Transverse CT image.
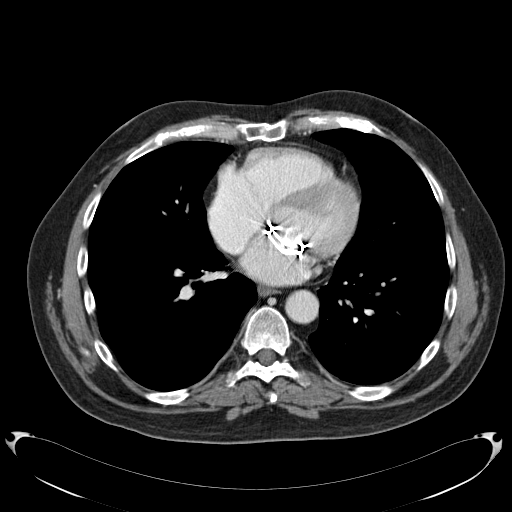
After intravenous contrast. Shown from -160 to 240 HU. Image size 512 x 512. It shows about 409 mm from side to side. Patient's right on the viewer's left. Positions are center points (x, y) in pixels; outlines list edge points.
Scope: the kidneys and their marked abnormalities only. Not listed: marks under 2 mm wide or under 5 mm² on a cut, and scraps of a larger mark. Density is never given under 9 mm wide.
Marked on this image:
No kidney is on this slice, which lies about 8 cm above the level of the kidneys.